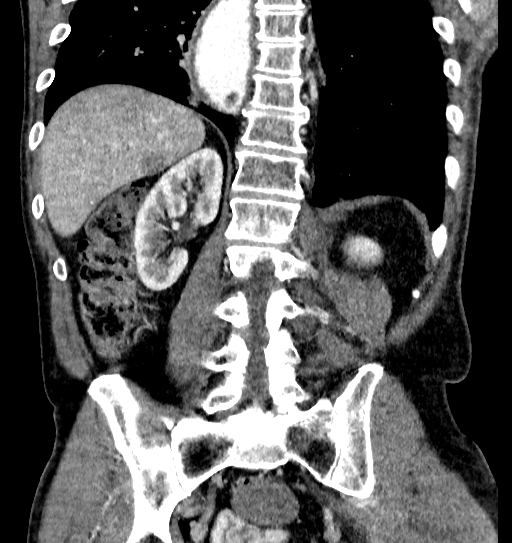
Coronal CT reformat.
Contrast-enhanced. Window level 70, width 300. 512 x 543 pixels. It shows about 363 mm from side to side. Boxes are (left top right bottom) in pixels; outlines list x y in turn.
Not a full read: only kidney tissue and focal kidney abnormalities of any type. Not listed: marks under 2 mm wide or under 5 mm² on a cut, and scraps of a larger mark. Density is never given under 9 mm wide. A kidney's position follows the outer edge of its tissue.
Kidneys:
Right kidney tissue: outline (206 146 212 147 216 151 223 165 223 180 220 193 219 209 216 216 208 225 196 224 194 216 199 194 203 188 202 181 198 176 197 176 183 186 183 189 186 192 186 209 178 209 174 212 166 210 161 222 162 229 155 226 149 234 146 240 150 245 150 249 147 252 148 252 158 255 162 259 173 249 182 248 187 250 188 262 181 276 169 289 152 291 142 282 137 266 135 238 138 213 144 199 151 189 173 165 178 163 190 154). The left renal parenchyma is at (345 235 383 266).
- 23 x 17 mm abnormality of the right kidney, at (145 225 172 256); average density 50 HU, hypodense to the adjacent parenchyma (120 HU).
No focal abnormality is marked in the left kidney on this image.